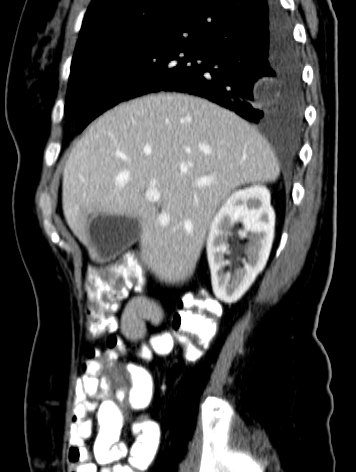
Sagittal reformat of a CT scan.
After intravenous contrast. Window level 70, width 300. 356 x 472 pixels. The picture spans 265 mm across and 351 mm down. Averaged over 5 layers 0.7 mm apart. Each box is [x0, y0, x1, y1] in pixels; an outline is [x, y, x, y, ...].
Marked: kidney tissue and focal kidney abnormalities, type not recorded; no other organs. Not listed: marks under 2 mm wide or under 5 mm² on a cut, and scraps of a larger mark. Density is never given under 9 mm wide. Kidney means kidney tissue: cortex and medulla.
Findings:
The right renal parenchyma is at [204, 183, 278, 306].
No focal abnormality is marked in the right kidney on this image.